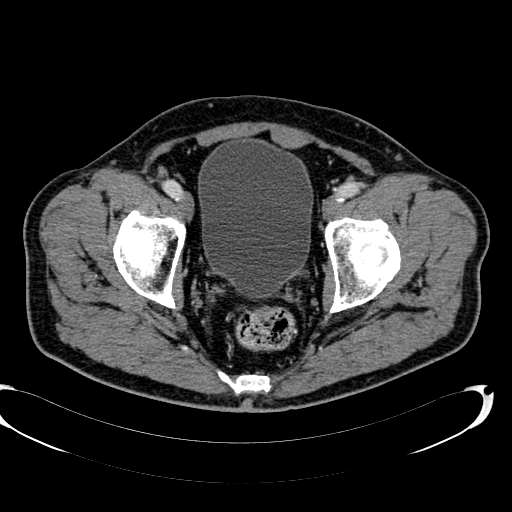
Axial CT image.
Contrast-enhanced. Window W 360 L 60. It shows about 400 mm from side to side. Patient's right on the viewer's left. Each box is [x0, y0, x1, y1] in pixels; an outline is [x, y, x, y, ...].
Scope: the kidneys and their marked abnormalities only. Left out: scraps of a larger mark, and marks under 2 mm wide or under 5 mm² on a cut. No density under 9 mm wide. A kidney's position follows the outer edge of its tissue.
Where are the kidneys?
No kidney is on this slice, which lies about 14 cm below the level of the kidney.
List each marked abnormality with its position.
None.